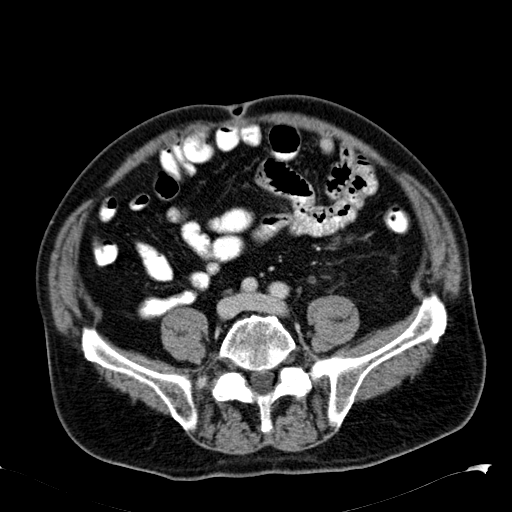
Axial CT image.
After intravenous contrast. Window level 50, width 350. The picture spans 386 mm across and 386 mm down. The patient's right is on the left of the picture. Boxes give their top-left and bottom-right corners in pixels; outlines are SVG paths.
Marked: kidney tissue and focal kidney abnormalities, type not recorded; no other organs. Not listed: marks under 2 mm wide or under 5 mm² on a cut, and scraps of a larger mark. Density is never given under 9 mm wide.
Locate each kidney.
The slice lies below the level of the kidney, by less than 3 cm; no kidney tissue is cut.
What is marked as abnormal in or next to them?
None.